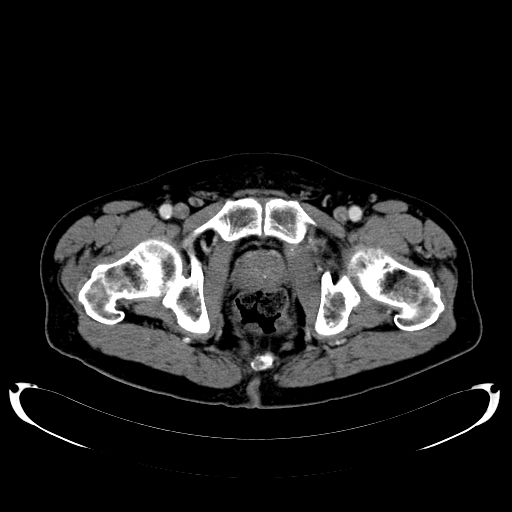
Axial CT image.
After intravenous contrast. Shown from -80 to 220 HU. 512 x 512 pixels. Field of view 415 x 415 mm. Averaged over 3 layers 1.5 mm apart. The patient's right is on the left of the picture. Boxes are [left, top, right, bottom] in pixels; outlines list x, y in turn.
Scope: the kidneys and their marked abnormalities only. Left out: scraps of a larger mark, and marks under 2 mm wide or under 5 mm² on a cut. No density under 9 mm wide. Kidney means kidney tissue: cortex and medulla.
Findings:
No kidney is on this slice, which lies about 20 cm below the level of the kidneys.